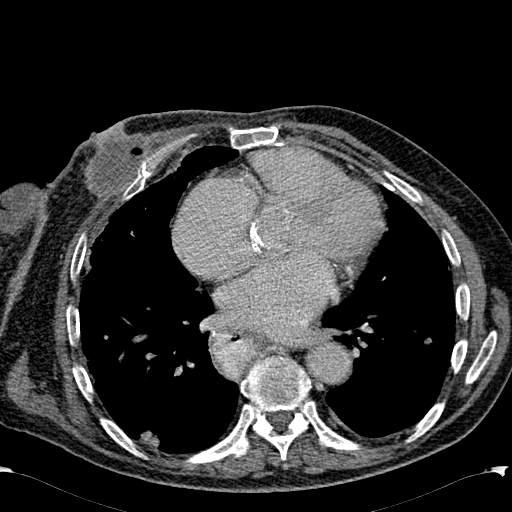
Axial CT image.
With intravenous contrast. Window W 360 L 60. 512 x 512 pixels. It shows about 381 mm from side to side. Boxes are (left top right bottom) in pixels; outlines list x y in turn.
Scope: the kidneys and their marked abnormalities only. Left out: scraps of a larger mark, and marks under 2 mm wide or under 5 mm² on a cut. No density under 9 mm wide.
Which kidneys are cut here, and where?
No kidney is on this slice, which lies about 10 cm above the level of the kidneys.
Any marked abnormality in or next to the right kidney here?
No.
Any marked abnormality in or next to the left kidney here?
No.